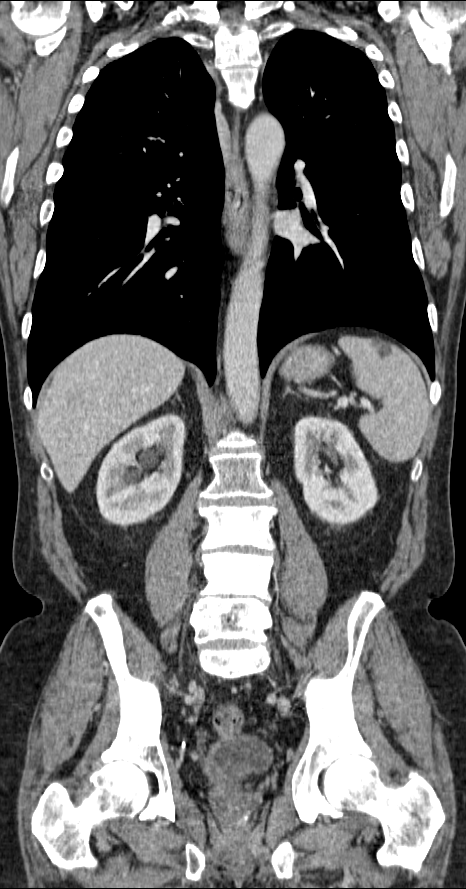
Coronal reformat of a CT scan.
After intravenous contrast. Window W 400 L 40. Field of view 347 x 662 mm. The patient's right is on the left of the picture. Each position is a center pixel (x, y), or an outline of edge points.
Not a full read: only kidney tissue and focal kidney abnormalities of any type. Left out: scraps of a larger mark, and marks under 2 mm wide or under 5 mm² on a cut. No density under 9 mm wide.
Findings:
Right kidney tissue: outline (167, 413) (175, 413) (178, 417) (182, 419) (185, 425) (185, 443) (184, 455) (182, 457) (182, 472) (177, 488) (165, 507) (147, 520) (139, 524) (131, 524) (129, 526) (112, 524) (104, 518) (100, 511) (96, 496) (96, 484) (98, 482) (99, 472) (103, 460) (112, 446) (121, 437) (129, 433) (132, 429) (136, 429) (138, 427) (146, 425). Left kidney tissue: outline (303, 417) (330, 417) (335, 421) (339, 421) (349, 429) (353, 435) (354, 440) (358, 444) (362, 454) (369, 464) (374, 482) (376, 484) (377, 502) (364, 516) (350, 524) (330, 524) (325, 520) (322, 520) (311, 510) (305, 500) (303, 487) (297, 478) (297, 473) (295, 471) (294, 464) (294, 433) (297, 423).
No focal lesion is recorded in either kidney on this cut.